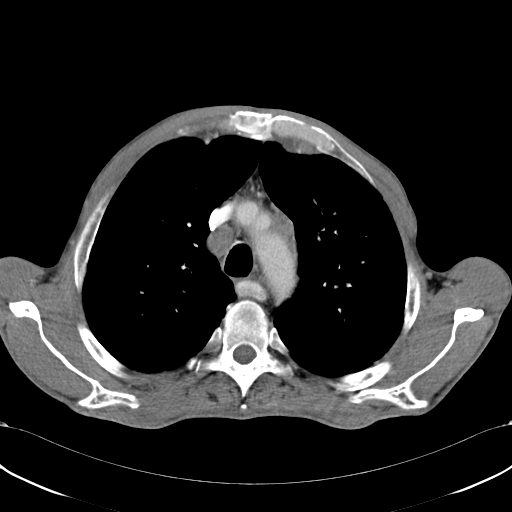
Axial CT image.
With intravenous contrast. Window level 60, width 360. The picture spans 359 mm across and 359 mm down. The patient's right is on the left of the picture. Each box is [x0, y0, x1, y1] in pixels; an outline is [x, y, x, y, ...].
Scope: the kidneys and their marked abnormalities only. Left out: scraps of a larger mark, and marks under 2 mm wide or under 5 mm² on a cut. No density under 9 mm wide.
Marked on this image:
This slice is about 24 cm above the level of the kidney and shows no kidney.